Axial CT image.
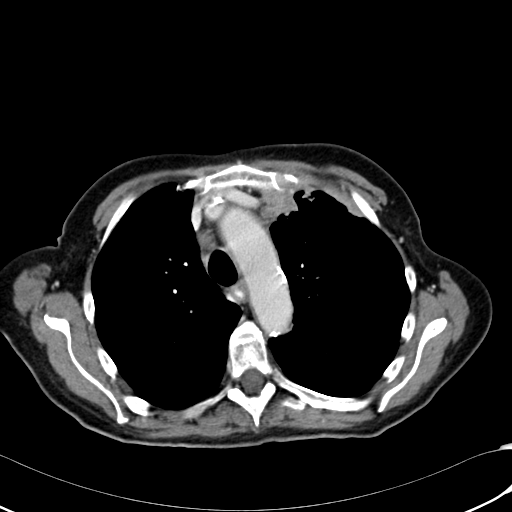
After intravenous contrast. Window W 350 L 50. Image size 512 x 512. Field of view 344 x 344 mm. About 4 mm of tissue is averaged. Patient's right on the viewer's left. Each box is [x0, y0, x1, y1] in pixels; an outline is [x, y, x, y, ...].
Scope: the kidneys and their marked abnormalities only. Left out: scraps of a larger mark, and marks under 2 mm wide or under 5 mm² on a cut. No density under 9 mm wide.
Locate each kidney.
This slice is roughly 17 cm above the level of the kidneys and shows no kidney.
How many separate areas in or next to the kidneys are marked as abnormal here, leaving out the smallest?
None.